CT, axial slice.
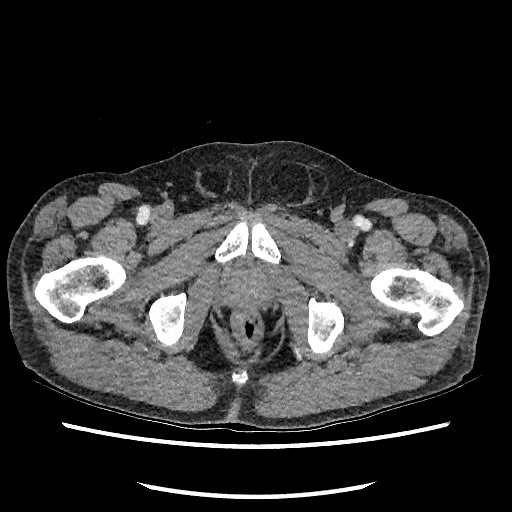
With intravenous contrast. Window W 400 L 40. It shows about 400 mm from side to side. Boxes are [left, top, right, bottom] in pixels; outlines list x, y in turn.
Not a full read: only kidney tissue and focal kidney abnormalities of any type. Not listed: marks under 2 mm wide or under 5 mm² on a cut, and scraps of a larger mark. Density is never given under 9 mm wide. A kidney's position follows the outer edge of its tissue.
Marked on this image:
The slice lies below the level of the kidneys, by about 21 cm; no kidney tissue is cut.